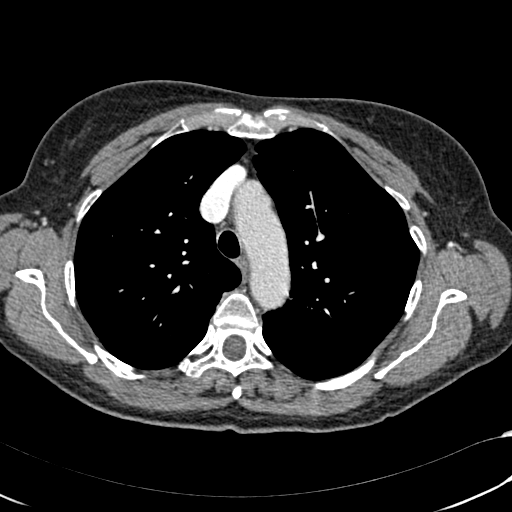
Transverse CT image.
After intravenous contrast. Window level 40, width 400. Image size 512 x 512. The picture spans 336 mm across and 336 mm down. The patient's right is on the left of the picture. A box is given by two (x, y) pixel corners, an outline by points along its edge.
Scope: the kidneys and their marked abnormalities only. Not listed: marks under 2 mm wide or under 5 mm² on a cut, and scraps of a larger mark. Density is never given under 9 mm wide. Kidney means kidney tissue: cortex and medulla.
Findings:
This slice is about 19 cm above the level of the kidneys and shows no kidney.